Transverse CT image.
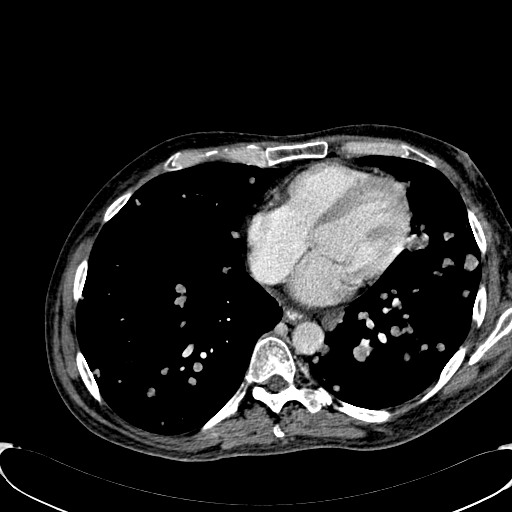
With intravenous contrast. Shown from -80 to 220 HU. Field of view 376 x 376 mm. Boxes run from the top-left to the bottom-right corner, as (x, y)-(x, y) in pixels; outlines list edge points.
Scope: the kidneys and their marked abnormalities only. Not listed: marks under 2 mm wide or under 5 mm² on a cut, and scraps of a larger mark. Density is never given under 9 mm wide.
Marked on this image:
This slice is about 10 cm above the level of the kidneys and shows no kidney.